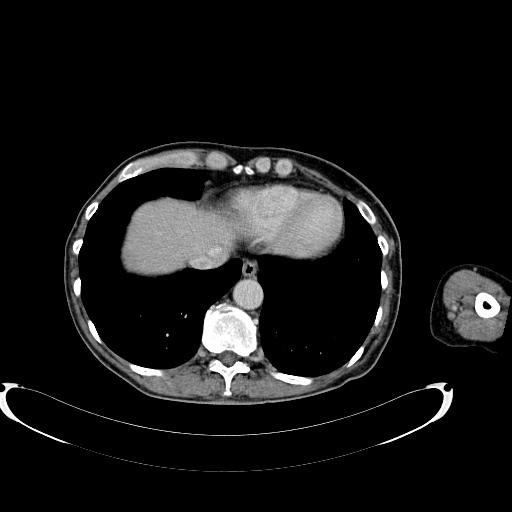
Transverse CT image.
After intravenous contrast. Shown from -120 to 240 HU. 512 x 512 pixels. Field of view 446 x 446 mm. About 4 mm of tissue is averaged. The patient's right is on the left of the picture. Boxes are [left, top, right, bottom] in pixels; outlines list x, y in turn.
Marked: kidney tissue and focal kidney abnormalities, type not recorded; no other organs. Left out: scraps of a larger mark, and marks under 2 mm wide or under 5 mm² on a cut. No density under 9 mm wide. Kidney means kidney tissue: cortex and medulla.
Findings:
No kidney is on this slice, which lies about 5 cm above the level of the kidneys.